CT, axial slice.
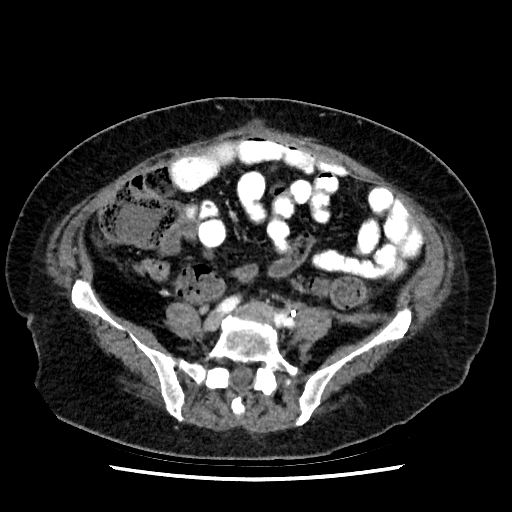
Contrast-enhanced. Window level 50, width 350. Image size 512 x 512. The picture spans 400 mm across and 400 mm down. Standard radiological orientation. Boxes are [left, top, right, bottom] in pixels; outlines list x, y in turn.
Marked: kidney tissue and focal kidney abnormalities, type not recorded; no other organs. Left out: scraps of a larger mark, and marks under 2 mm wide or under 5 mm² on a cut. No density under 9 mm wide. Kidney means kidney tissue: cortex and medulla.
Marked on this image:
The slice lies below the level of the kidneys, by roughly 4 cm; no kidney tissue is cut.